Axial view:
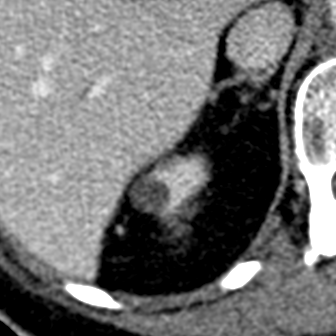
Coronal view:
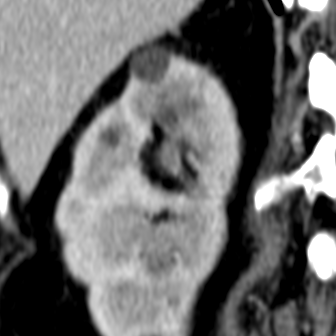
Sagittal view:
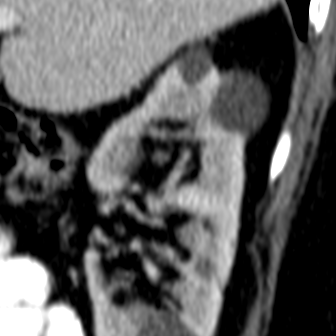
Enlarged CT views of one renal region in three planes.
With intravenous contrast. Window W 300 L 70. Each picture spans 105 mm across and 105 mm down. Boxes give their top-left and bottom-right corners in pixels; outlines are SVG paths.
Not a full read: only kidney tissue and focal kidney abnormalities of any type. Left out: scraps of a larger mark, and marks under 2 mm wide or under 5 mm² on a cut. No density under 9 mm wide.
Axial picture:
Right kidney tissue: outline M178 156H204L209 161V171L203 185L205 187V194L196 206L190 220L183 225H179L170 234L162 229V221L160 219L151 217L152 212H158L166 208V204L170 198L168 188L154 178H150L149 174L162 163Z, cut through its upper third.
The right kidney has a focal abnormality of 13 x 12 mm, lateral part, at x1=127 y1=176 x2=172 y2=216; average density 15 HU, close to water in density, lower than the kidney tissue beside it (about 80 HU).
Focal abnormality of the right kidney, at x1=170 y1=221 x2=196 y2=240; seen only at its margin on this cut.
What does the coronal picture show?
Right kidney tissue: outline M171 51H177L189 59L202 61L206 70L220 76L225 95L235 117L240 138V151L237 160V169L225 204L224 237L213 268L195 298L190 317V327L185 335H104L93 316L87 293L69 270L61 236L58 231V208L70 177L76 149L85 129L92 124L97 115L127 86L130 76L134 75L147 85L159 83L168 65Z.
- 6 x 5 mm focal abnormality of the right kidney, lateral upper third, at x1=100 y1=126 x2=122 y2=148.
- 14 x 12 mm focal abnormality of the right kidney, upper third, at x1=127 y1=43 x2=172 y2=87.
- The right kidney has a focal abnormality of 6 x 5 mm, at x1=147 y1=255 x2=168 y2=276.
- Focal abnormality of the right kidney, at x1=155 y1=102 x2=183 y2=130; only its edge is cut here.
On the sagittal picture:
Right kidney tissue: in two parts, outline M92 249L99 254L101 282L117 308L124 309L129 306H147L156 311L139 332L138 335H97L94 304L90 297L85 274L86 255Z and outline M213 62L222 70L223 83L211 109V116L216 122L231 132L248 135L245 147V188L240 204L239 230L232 270L221 293L218 328L214 335H194L180 317L178 296L184 247L182 206L186 193L198 169L202 149L198 136L191 129L178 123H165L151 126L141 134L130 150L126 179L115 189L106 193L97 191L89 179V172L93 153L101 143L113 121L131 112L144 95L156 85L158 78L174 63H177L185 81L192 87L202 79Z (partly outside the picture).
Focal abnormality of the right kidney, at x1=136 y1=308 x2=196 y2=335; partly outside the picture.
Focal abnormality of the right kidney, upper third, 14 x 10 mm, at x1=176 y1=43 x2=215 y2=89.
Focal abnormality of the right kidney, 7 x 6 mm, at x1=193 y1=255 x2=215 y2=281.
Focal abnormality of the right kidney, posterior upper third, 21 x 19 mm, at x1=208 y1=65 x2=272 y2=136.
The focal abnormality at x1=127 y1=176 x2=172 y2=216 (axial), x1=127 y1=43 x2=172 y2=87 (coronal) and x1=176 y1=43 x2=215 y2=89 (sagittal) is one and the same: right kidney, upper third, transverse 13 mm, AP 11 mm, craniocaudal 13 mm.